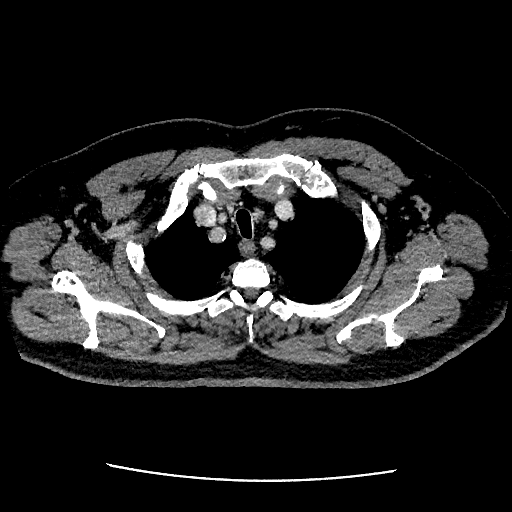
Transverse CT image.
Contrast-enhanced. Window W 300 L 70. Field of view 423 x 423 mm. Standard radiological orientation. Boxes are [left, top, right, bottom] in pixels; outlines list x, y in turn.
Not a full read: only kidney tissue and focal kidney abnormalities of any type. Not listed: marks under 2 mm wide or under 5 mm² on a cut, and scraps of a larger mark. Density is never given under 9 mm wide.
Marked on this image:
No kidney is on this slice, which lies roughly 25 cm above the level of the kidneys.